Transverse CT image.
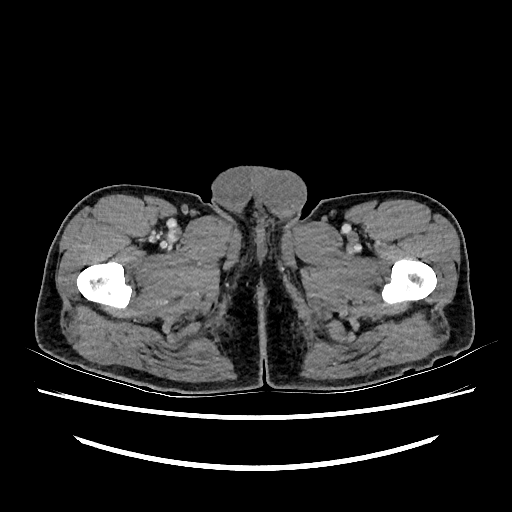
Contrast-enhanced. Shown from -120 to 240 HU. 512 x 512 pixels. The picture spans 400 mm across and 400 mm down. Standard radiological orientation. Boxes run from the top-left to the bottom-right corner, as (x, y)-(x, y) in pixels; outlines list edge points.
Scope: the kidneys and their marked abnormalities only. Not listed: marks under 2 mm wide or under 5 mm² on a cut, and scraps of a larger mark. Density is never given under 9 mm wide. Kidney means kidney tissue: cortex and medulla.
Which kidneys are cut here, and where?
The slice lies below the level of the kidneys, by roughly 25 cm; no kidney tissue is cut.
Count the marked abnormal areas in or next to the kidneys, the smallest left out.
None.